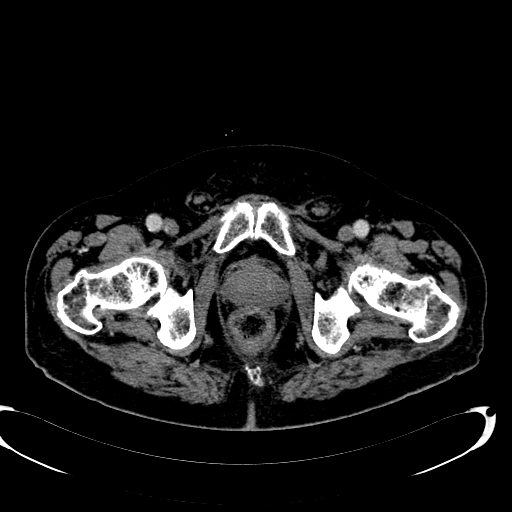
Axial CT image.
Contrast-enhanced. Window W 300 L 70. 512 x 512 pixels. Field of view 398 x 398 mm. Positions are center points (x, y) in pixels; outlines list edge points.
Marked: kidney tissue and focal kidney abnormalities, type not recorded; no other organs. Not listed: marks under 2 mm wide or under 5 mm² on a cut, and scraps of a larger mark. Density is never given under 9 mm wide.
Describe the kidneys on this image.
This slice is about 21 cm below the level of the kidneys and shows no kidney.